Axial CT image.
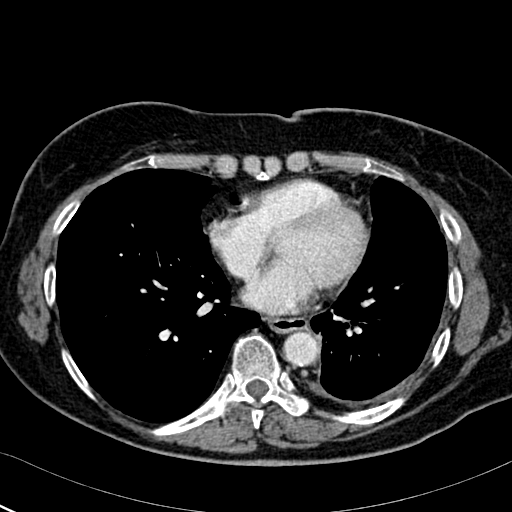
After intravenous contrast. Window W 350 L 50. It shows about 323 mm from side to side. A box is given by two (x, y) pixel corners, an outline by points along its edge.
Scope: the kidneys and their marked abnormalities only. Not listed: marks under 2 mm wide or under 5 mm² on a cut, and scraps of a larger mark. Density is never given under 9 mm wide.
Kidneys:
This slice is roughly 10 cm above the level of the kidneys and shows no kidney.